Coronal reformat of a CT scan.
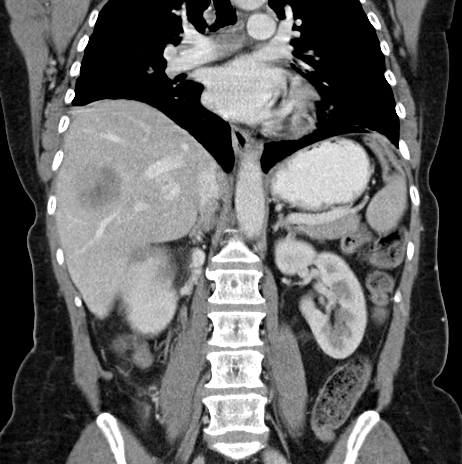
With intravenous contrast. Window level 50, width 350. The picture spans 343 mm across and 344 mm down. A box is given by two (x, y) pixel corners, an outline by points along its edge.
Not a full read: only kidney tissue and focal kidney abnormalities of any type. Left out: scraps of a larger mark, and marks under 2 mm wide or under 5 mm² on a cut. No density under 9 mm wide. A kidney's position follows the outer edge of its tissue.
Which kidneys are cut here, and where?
Right kidney tissue: outline (152, 250) (160, 250) (164, 256) (167, 262) (167, 278) (170, 283) (176, 288) (178, 301) (173, 318) (166, 328) (156, 336) (145, 337) (133, 331) (126, 318) (126, 314) (124, 312) (123, 307) (123, 289) (128, 283) (130, 273) (134, 264) (139, 261) (146, 261) (150, 259) (153, 256) (150, 252). Left kidney tissue: outline (283, 238) (292, 238) (295, 240) (305, 242) (309, 244) (318, 253) (322, 253) (326, 251) (336, 254) (347, 263) (360, 283) (366, 301) (367, 326) (359, 346) (351, 355) (344, 360) (332, 359) (322, 351) (299, 305) (303, 298) (310, 298) (312, 299) (318, 309) (320, 309) (323, 312) (325, 311) (324, 306) (321, 302) (322, 290) (325, 288) (325, 286) (322, 283) (317, 271) (314, 268) (311, 267) (306, 272) (295, 275) (286, 275) (281, 272) (276, 264) (275, 247) (277, 242).
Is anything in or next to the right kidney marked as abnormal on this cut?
Yes. Focal abnormality of the right kidney, at (131, 252)-(150, 260); only its edge is cut here.
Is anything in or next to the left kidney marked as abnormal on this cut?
No. The left kidney shows no marked focal abnormality here.